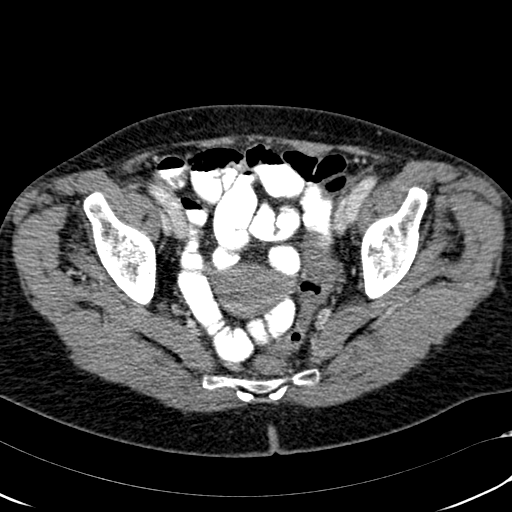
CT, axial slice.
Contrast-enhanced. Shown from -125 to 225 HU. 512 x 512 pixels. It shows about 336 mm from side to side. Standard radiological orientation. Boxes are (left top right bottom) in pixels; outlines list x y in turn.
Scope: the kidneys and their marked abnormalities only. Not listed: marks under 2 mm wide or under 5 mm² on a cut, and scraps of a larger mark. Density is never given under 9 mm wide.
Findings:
No kidney is on this slice, which lies roughly 12 cm below the level of the kidneys.